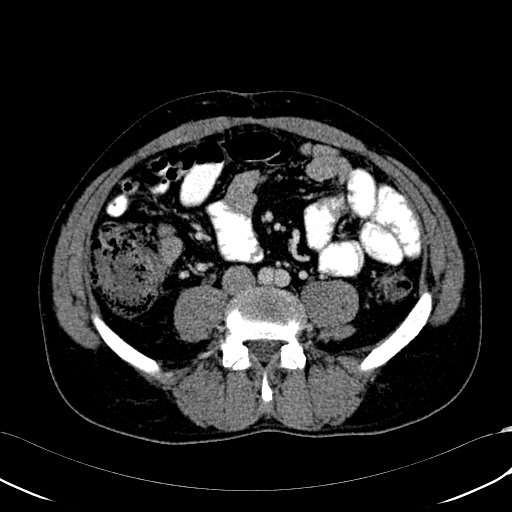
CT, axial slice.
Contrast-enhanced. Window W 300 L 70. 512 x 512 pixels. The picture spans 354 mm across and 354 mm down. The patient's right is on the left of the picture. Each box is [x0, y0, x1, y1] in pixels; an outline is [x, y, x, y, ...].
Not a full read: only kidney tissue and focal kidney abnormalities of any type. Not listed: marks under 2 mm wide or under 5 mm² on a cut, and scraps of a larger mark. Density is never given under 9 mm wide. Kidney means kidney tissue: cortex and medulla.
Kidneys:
The slice lies below the level of the kidneys, by less than 3 cm; no kidney tissue is cut.